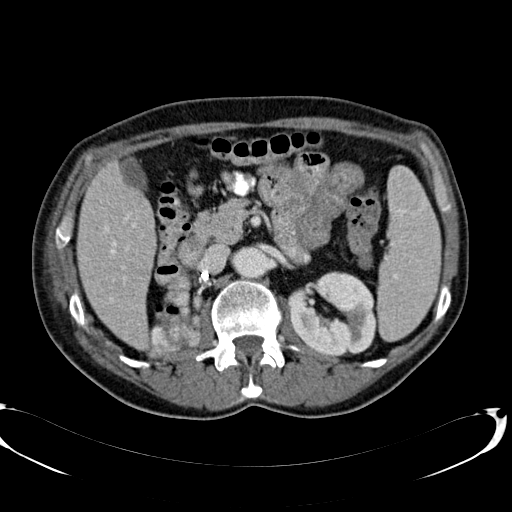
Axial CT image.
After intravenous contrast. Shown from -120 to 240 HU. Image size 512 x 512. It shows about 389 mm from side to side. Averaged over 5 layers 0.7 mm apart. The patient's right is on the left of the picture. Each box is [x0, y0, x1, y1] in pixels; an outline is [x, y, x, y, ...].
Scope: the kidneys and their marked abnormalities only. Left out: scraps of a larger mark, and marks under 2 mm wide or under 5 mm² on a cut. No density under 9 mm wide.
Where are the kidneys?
The right kidney is absent. Left kidney tissue: [286, 270, 378, 357]; the slice crosses its middle third.
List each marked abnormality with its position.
None to list on this cut.